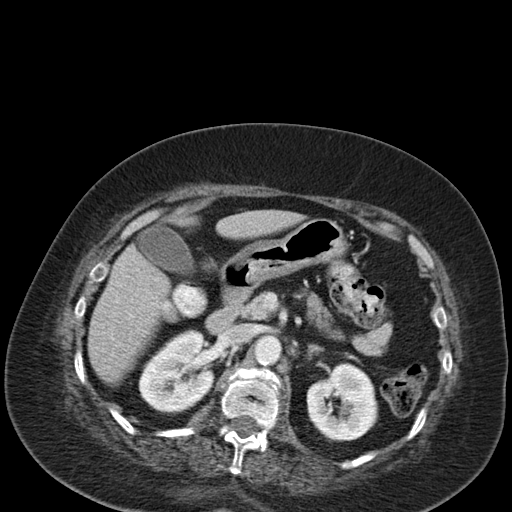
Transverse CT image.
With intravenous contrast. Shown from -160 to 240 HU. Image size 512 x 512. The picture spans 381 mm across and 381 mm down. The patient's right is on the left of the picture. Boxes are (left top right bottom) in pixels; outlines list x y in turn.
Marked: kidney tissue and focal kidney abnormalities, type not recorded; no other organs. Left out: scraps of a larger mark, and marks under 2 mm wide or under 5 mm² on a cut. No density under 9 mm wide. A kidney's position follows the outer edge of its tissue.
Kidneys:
Right kidney tissue: (137 330 216 415). The left renal parenchyma is at (305 362 378 443), cut through its upper pole.
No focal abnormality is marked in either kidney on this image.